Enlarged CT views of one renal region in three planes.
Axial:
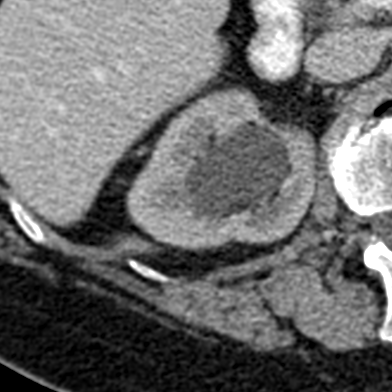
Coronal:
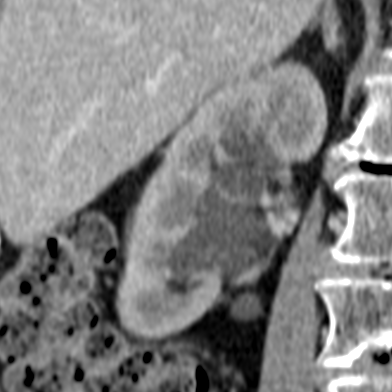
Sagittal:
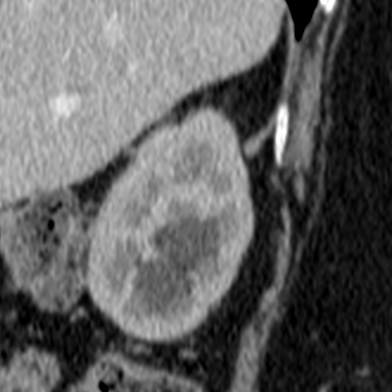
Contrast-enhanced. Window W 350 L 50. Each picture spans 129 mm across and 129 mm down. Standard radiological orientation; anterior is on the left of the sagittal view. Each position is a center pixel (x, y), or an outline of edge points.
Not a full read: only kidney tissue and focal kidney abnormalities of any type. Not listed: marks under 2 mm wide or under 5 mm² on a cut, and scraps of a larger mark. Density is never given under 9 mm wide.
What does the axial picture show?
Right kidney tissue: outline (216, 91) (234, 91) (244, 99) (247, 94) (253, 98) (256, 101) (256, 125) (239, 126) (219, 136) (211, 149) (211, 156) (208, 164) (199, 175) (199, 200) (202, 206) (212, 216) (247, 214) (257, 209) (268, 209) (270, 207) (289, 167) (289, 158) (280, 142) (280, 131) (282, 129) (288, 126) (295, 126) (301, 129) (313, 148) (315, 190) (301, 223) (287, 237) (277, 242) (225, 240) (223, 241) (225, 243) (222, 247) (181, 247) (179, 245) (169, 245) (159, 240) (143, 224) (133, 221) (130, 218) (128, 213) (130, 194) (144, 172) (156, 141) (190, 105) (199, 98), cut through its mid portion.
No focal lesion is recorded in the right kidney on this cut.
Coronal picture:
Right kidney tissue: outline (284, 62) (295, 62) (305, 67) (315, 77) (322, 88) (326, 112) (324, 138) (320, 142) (318, 148) (301, 162) (283, 162) (273, 153) (245, 139) (239, 140) (233, 146) (231, 152) (226, 155) (217, 166) (203, 200) (199, 205) (192, 235) (184, 241) (182, 252) (177, 259) (178, 273) (174, 281) (174, 286) (176, 288) (181, 288) (184, 286) (185, 276) (189, 267) (214, 265) (218, 268) (222, 277) (218, 301) (198, 320) (193, 322) (186, 329) (179, 331) (170, 339) (144, 340) (133, 337) (122, 323) (118, 306) (118, 291) (125, 272) (128, 237) (132, 219) (142, 193) (173, 139) (188, 122) (200, 104) (221, 86) (232, 82) (238, 77) (245, 74) (259, 74).
No focal abnormality is marked in the right kidney on this image.
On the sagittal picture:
Right kidney tissue: outline (202, 109) (215, 110) (224, 115) (235, 135) (252, 199) (254, 234) (238, 264) (233, 283) (213, 306) (206, 319) (196, 329) (190, 331) (184, 338) (175, 340) (130, 339) (114, 324) (108, 315) (100, 309) (90, 292) (88, 281) (88, 236) (90, 229) (100, 209) (101, 202) (111, 191) (123, 169) (140, 146) (159, 130) (166, 129) (179, 122) (189, 113).
No focal lesion is recorded in the right kidney on this cut.